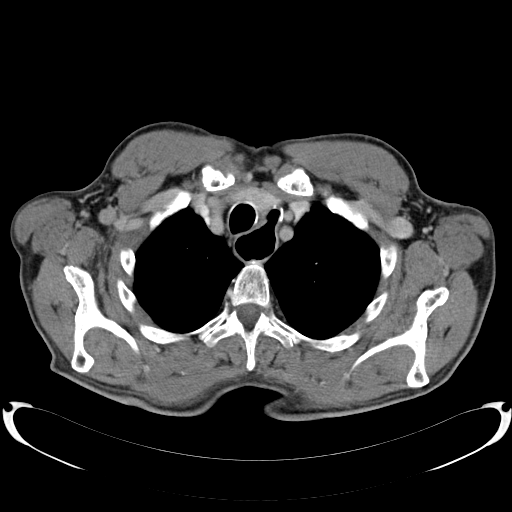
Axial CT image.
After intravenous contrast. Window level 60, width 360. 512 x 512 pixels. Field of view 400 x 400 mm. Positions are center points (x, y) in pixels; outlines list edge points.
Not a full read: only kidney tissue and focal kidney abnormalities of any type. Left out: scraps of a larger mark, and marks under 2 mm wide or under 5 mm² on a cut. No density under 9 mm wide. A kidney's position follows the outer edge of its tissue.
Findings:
No kidney is on this slice, which lies about 18 cm above the level of the kidneys.